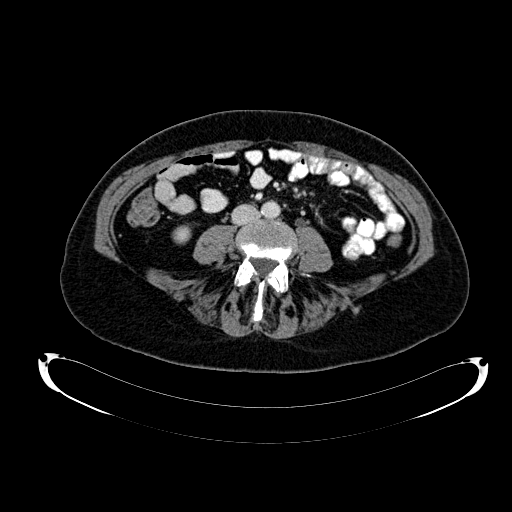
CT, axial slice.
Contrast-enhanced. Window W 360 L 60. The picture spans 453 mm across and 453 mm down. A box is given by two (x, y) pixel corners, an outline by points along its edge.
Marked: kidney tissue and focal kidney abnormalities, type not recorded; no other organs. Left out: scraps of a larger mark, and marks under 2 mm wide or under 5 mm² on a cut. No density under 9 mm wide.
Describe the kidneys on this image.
Right kidney (171, 222)-(193, 246); the slice crosses its lower pole. The left kidney is not seen on this cut.
The right kidney shows no marked focal lesion here.